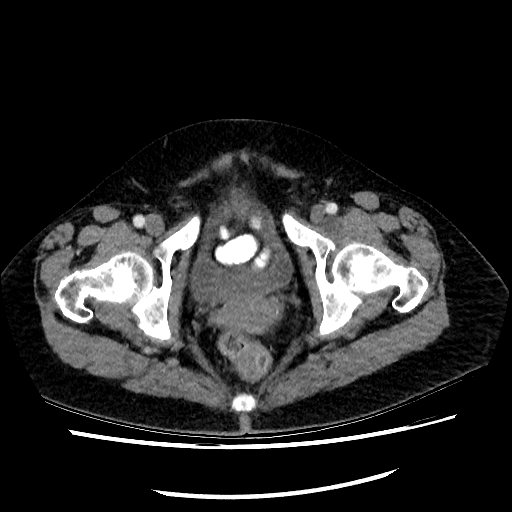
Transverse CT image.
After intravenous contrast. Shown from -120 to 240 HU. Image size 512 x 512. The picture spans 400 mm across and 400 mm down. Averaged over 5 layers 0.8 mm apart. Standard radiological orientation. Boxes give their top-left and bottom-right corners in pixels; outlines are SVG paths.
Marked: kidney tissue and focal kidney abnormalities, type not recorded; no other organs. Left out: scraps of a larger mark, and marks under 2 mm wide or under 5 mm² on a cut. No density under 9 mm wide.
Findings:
No kidney is on this slice, which lies about 15 cm below the level of the kidneys.